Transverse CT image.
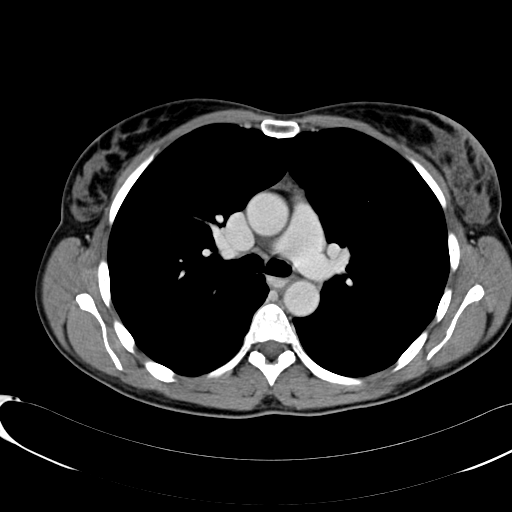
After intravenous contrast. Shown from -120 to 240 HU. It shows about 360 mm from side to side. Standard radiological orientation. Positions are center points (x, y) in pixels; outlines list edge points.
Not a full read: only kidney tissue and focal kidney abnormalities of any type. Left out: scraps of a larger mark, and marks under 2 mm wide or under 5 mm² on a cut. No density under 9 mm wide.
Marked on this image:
This slice is roughly 14 cm above the level of the kidneys and shows no kidney.